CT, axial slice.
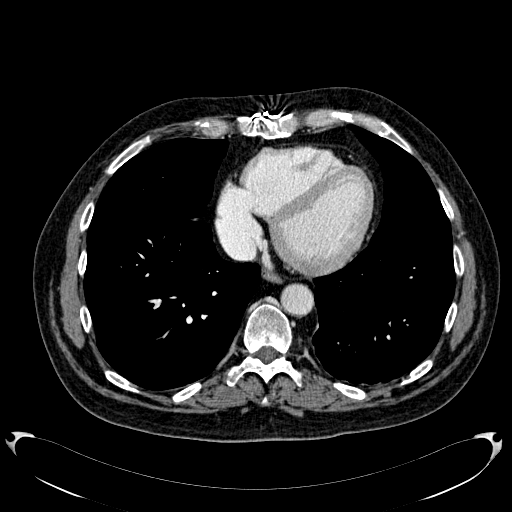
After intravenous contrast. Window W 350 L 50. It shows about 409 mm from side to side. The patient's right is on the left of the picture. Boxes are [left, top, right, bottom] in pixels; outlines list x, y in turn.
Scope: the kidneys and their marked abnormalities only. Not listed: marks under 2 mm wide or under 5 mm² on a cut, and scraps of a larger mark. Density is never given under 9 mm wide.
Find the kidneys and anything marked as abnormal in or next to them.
The slice lies above the level of the kidneys, by about 5 cm; no kidney tissue is cut.